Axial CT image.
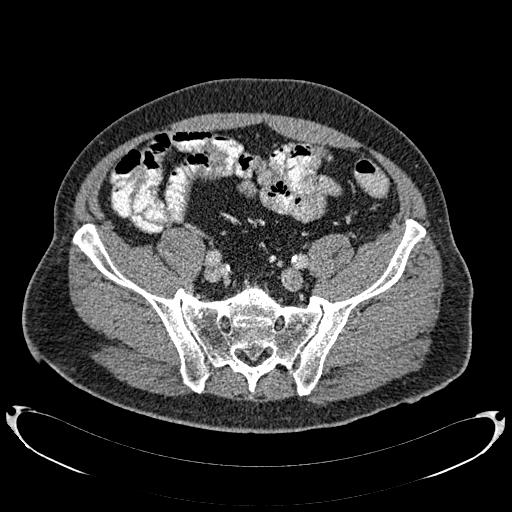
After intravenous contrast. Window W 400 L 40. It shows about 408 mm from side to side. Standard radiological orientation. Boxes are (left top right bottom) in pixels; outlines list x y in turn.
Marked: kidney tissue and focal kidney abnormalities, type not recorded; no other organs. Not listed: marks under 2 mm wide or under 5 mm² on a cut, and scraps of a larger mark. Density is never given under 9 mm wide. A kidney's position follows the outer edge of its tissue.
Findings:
The slice lies below the level of the kidneys, by roughly 5 cm; no kidney tissue is cut.